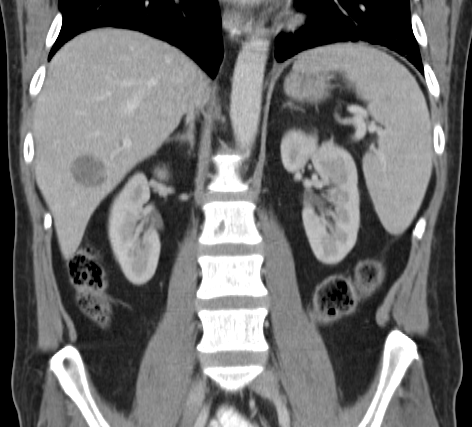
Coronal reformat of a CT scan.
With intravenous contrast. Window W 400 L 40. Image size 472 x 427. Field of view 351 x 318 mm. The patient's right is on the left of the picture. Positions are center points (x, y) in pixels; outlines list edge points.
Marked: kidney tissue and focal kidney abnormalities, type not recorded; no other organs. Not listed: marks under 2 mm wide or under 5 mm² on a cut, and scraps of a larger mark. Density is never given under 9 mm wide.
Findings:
Right kidney tissue: outline (137, 173) (143, 173) (149, 183) (149, 199) (143, 207) (143, 211) (140, 215) (139, 220) (139, 223) (143, 223) (140, 235) (142, 236) (144, 232) (149, 228) (156, 228) (160, 240) (160, 254) (157, 268) (151, 280) (147, 284) (132, 284) (128, 280) (113, 253) (109, 237) (110, 213) (114, 200) (126, 183). Left kidney tissue: outline (292, 130) (299, 130) (306, 134) (314, 136) (320, 145) (321, 143) (332, 141) (337, 146) (344, 149) (351, 156) (357, 168) (360, 212) (358, 236) (356, 239) (355, 246) (339, 264) (323, 264) (317, 259) (312, 251) (304, 225) (302, 223) (302, 210) (305, 205) (310, 205) (314, 208) (315, 213) (324, 216) (328, 220) (328, 222) (331, 224) (333, 222) (332, 211) (334, 206) (328, 194) (329, 188) (320, 179) (310, 160) (300, 171) (296, 173) (290, 173) (284, 167) (280, 155) (280, 146) (285, 134).
No focal abnormality is recorded in either kidney on this cut.